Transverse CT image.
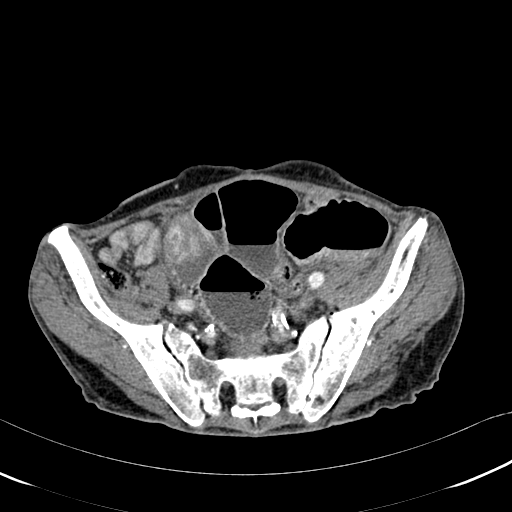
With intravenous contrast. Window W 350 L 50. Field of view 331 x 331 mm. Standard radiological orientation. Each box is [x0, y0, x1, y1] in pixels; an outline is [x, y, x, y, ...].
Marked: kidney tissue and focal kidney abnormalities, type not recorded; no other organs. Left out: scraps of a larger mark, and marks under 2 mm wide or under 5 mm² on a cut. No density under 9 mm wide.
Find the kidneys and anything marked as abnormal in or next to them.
The slice lies below the level of the kidneys, by about 12 cm; no kidney tissue is cut.